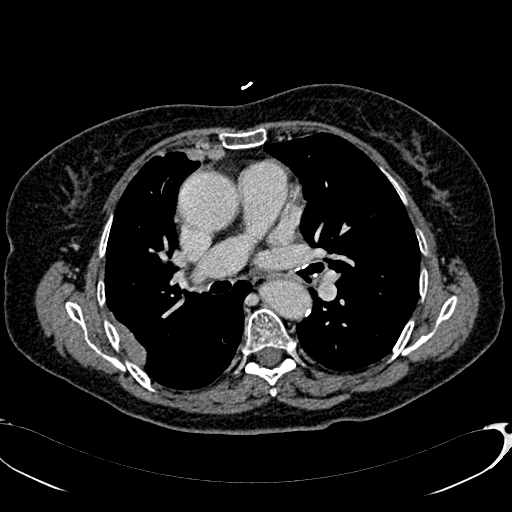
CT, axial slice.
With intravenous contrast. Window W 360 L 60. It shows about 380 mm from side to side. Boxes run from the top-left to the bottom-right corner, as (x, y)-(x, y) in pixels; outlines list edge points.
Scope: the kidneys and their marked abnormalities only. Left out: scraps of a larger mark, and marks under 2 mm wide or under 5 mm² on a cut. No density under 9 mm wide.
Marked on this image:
No kidney is on this slice, which lies about 15 cm above the level of the kidneys.